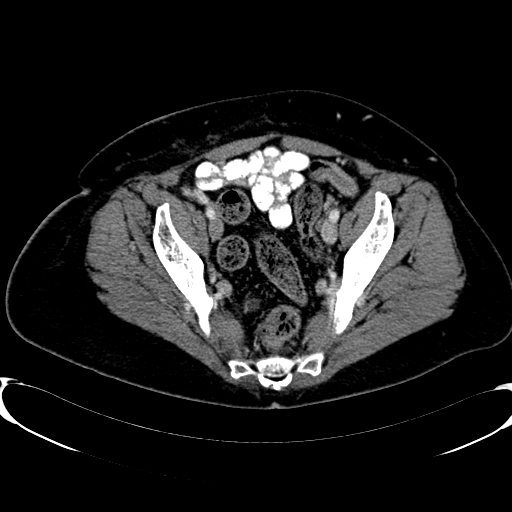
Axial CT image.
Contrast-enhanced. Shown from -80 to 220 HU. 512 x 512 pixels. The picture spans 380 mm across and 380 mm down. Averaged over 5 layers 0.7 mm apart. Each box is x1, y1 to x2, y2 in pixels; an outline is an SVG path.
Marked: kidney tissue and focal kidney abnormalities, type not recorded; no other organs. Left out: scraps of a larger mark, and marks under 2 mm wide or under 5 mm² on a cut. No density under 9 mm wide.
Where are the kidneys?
This slice is roughly 11 cm below the level of the kidneys and shows no kidney.
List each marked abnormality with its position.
None.